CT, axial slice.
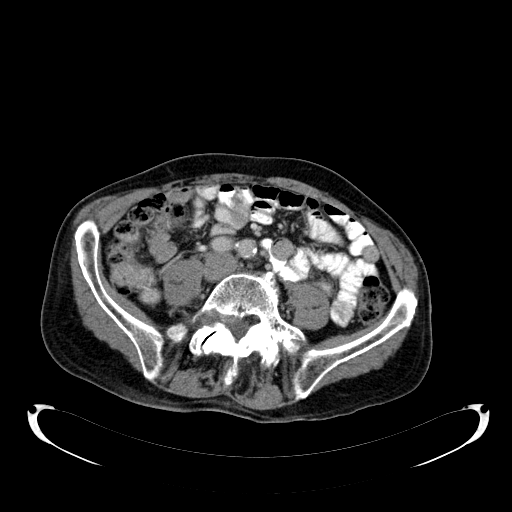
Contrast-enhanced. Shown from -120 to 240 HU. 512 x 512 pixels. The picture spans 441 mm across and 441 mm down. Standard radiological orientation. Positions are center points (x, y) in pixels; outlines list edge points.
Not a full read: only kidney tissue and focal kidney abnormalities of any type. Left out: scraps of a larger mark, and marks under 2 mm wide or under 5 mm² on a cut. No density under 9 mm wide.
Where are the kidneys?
Right kidney tissue: outline (152, 288) (158, 288) (161, 291) (161, 298) (158, 303) (152, 305) (144, 303) (140, 300) (140, 294) (141, 293), at the level of its lower pole. The left kidney is not seen on this cut.
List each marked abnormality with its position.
No abnormality is recorded in the right kidney on this cut.